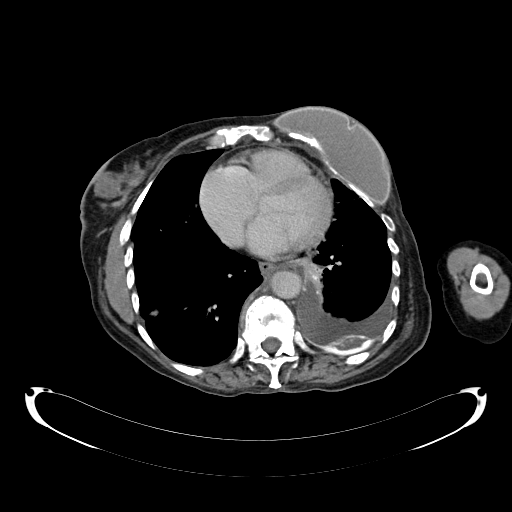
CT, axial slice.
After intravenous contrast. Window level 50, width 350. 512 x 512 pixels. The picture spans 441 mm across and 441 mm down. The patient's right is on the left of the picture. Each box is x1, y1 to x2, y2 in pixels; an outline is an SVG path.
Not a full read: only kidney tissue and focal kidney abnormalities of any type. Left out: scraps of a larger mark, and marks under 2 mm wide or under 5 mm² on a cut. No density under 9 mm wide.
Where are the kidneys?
No kidney is on this slice, which lies about 5 cm above the level of the kidneys.
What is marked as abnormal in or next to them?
None.